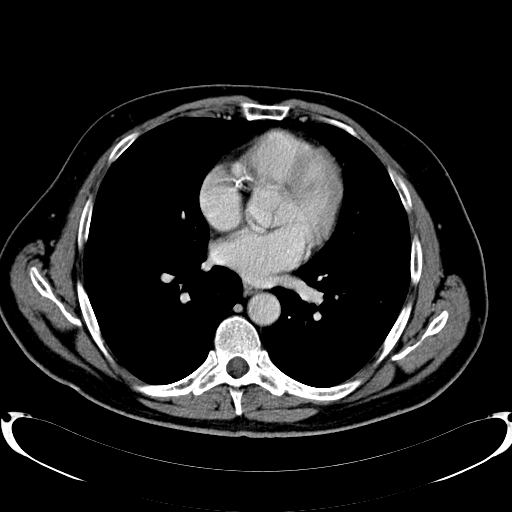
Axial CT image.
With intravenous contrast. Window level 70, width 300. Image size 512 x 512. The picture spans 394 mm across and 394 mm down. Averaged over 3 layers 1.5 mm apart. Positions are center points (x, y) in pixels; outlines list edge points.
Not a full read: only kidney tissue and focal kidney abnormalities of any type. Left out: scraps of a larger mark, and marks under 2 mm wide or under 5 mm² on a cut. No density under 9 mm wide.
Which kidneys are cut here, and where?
The slice lies above the level of the kidneys, by about 11 cm; no kidney tissue is cut.
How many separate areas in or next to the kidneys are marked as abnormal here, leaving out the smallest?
None.